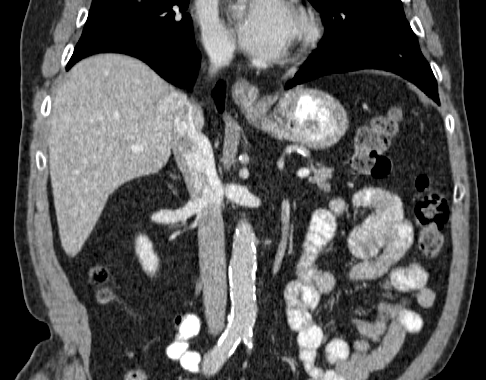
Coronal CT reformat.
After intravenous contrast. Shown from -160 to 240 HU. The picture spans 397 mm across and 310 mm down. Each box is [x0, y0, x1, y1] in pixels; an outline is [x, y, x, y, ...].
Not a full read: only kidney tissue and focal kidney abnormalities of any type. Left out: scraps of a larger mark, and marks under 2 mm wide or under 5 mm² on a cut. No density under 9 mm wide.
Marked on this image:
Right kidney tissue: outline [142, 235, 148, 237, 153, 246, 154, 253, 156, 257, 156, 270, 153, 274, 145, 270, 145, 267, 141, 262, 140, 256, 138, 253, 138, 241, 139, 237]. No left kidney on this image.
No focal abnormality is marked in the right kidney on this image.